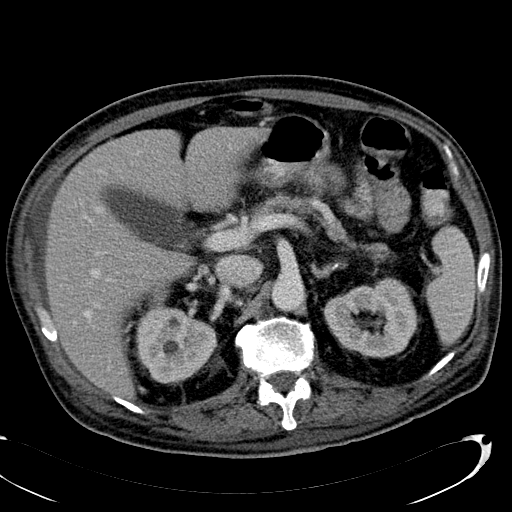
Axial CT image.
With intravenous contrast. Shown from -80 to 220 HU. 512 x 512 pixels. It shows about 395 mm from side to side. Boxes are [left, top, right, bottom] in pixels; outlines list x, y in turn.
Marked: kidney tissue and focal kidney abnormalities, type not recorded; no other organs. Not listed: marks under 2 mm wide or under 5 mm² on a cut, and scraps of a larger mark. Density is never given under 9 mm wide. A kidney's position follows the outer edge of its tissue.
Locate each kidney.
Right kidney tissue: outline [159, 289, 169, 290, 169, 296, 167, 297, 165, 302, 166, 307, 176, 308, 177, 310, 183, 311, 186, 318, 202, 321, 203, 323, 209, 325, 214, 329, 216, 336, 215, 349, 204, 366, 195, 372, 191, 377, 174, 384, 165, 384, 153, 380, 149, 370, 141, 363, 139, 355, 137, 354, 137, 329, 139, 328, 141, 319, 144, 317, 146, 312, 152, 307, 154, 294]. Left kidney tissue: outline [388, 279, 399, 281, 406, 288, 408, 295, 410, 296, 412, 305, 415, 308, 416, 312, 416, 331, 412, 335, 410, 341, 408, 342, 406, 349, 401, 354, 389, 356, 388, 358, 373, 358, 372, 356, 366, 356, 358, 353, 357, 351, 346, 349, 341, 345, 341, 343, 334, 336, 331, 329, 329, 328, 324, 315, 325, 306, 331, 299, 344, 296, 350, 290, 358, 288, 359, 286, 371, 286, 372, 288, 374, 288, 380, 281], cut through its upper third.
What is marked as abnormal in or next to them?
- The right kidney has a focal lesion of 10 x 8 mm, anterior part, at [168, 315, 182, 328].
No focal lesion is recorded in the left kidney on this cut.